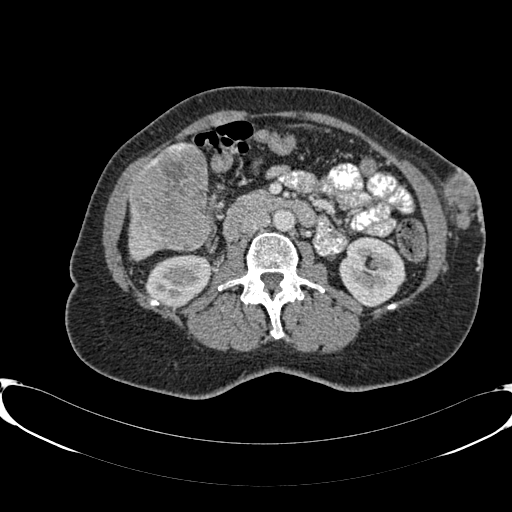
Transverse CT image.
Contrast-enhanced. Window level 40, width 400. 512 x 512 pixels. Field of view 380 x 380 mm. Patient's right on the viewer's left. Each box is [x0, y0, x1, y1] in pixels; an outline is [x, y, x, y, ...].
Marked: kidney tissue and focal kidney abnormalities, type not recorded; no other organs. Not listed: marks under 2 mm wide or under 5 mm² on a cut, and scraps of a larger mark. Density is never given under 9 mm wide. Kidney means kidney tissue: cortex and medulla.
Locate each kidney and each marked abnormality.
Right kidney tissue: outline [181, 256, 205, 257, 207, 262, 212, 267, 212, 274, 210, 275, 209, 282, 207, 283, 206, 287, 201, 292, 199, 292, 185, 306, 176, 307, 175, 309, 173, 307, 167, 306, 165, 303, 160, 302, 159, 300, 155, 300, 154, 297, 151, 296, 148, 292, 147, 283, 152, 269, 156, 265, 162, 263, 163, 261, 171, 259, 172, 257], cut through its lower pole. Left kidney tissue: outline [361, 237, 377, 238, 378, 240, 384, 241, 390, 247, 395, 249, 397, 254, 403, 260, 404, 271, 406, 272, 406, 278, 404, 279, 402, 286, 399, 288, 396, 294, 387, 302, 375, 307, 361, 305, 350, 294, 345, 284, 342, 282, 340, 275, 340, 265, 342, 260, 348, 255, 350, 244].
No focal abnormality is marked in either kidney on this image.